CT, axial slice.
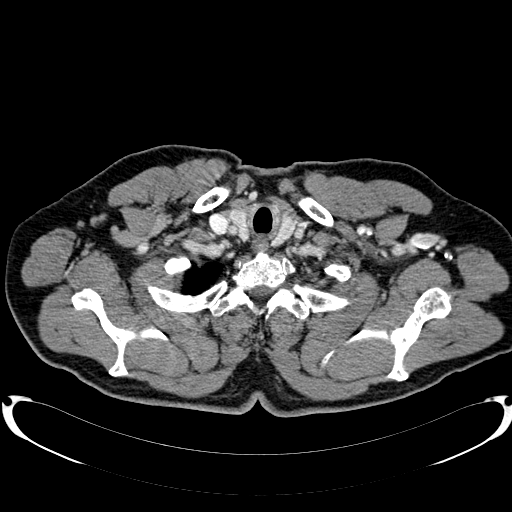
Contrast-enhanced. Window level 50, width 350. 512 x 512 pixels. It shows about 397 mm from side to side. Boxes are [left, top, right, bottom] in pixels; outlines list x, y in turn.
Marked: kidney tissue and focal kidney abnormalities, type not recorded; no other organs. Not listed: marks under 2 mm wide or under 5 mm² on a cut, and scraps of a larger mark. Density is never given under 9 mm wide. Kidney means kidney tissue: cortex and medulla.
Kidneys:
No kidney is on this slice, which lies about 27 cm above the level of the kidneys.